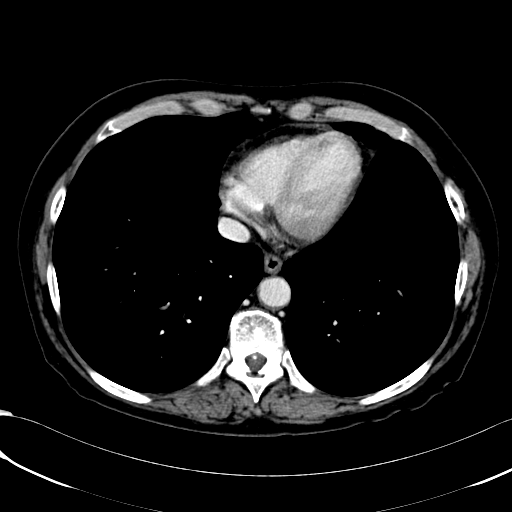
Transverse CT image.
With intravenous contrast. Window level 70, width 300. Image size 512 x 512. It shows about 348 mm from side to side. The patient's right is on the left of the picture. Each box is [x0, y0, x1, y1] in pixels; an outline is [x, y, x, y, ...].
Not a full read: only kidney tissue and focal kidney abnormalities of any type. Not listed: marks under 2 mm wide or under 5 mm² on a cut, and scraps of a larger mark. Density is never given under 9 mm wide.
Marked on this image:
This slice is about 7 cm above the level of the kidneys and shows no kidney.